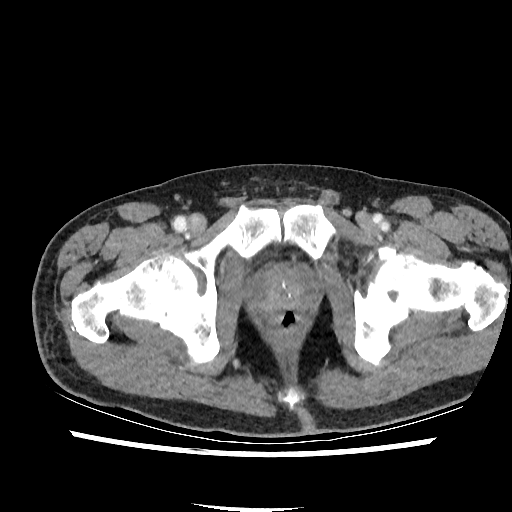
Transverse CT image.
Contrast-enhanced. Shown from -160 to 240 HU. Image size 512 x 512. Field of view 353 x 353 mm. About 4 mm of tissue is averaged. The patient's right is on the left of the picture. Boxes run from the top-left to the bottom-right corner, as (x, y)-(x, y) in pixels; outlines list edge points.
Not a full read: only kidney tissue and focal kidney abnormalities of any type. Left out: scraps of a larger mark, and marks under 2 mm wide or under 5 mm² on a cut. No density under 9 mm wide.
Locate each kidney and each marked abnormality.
This slice is about 20 cm below the level of the kidneys and shows no kidney.